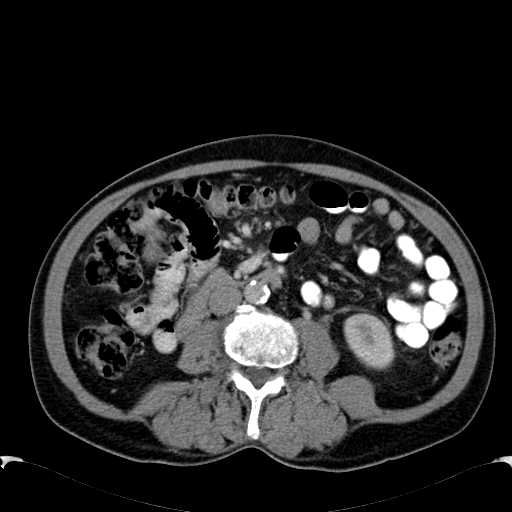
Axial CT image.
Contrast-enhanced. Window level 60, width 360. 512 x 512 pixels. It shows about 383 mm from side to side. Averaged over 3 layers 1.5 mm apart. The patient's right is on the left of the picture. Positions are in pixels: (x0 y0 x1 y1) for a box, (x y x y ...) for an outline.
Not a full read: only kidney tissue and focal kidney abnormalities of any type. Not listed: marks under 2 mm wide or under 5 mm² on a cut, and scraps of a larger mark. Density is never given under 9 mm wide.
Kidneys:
The right kidney is not seen on this cut. Left kidney tissue: outline (357 314 372 315 377 319 381 320 386 326 392 339 393 350 393 359 388 367 376 368 372 365 369 365 360 360 350 349 344 334 344 325 350 317), cut through its lower pole.
No focal lesion is recorded in the left kidney on this cut.